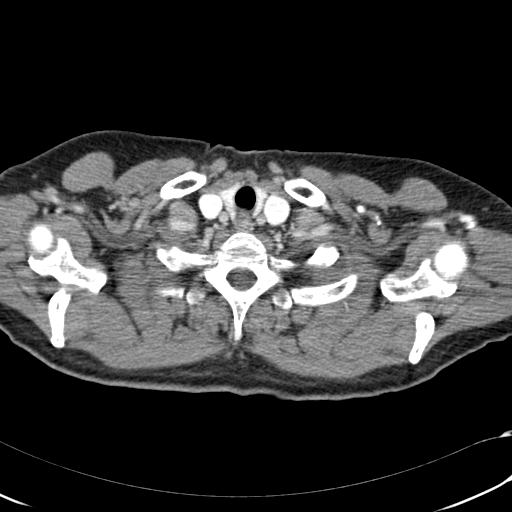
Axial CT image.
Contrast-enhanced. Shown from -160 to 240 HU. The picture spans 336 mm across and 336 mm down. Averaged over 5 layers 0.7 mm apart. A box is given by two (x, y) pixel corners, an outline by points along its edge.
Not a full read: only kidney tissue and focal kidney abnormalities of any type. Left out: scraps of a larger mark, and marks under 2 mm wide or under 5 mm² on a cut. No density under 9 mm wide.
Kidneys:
No kidney is on this slice, which lies about 26 cm above the level of the kidneys.